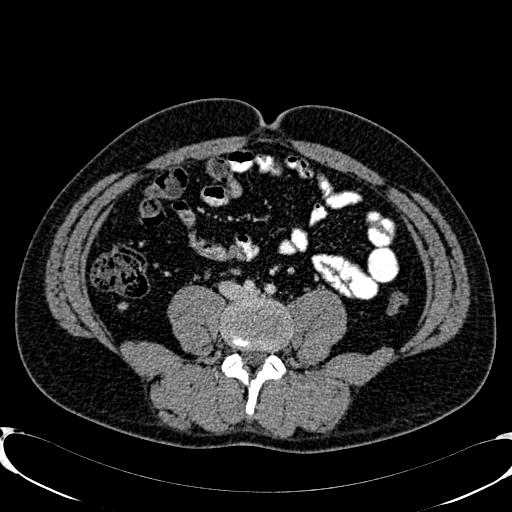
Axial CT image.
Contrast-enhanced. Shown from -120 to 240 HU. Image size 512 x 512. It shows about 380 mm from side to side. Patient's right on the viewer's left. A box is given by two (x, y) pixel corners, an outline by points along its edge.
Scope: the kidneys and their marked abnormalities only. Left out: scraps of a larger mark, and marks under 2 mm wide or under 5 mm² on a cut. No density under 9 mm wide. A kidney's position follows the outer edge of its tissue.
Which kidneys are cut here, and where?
The slice lies below the level of the kidneys, by about 5 cm; no kidney tissue is cut.
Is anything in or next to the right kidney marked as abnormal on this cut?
No.
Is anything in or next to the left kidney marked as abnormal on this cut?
No.